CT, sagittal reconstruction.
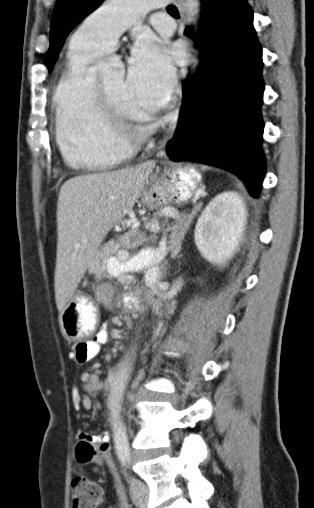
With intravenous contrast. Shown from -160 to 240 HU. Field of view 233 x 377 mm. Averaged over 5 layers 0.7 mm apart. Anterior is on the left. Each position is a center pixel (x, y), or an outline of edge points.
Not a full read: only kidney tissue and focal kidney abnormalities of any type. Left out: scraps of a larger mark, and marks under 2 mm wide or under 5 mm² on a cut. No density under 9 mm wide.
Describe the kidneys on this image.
Left kidney tissue: outline (227, 191) (235, 191) (241, 196) (245, 204) (247, 226) (236, 252) (225, 264) (217, 265) (205, 259) (196, 247) (195, 227) (199, 217) (209, 202) (214, 197).
The left kidney shows no marked abnormality here.